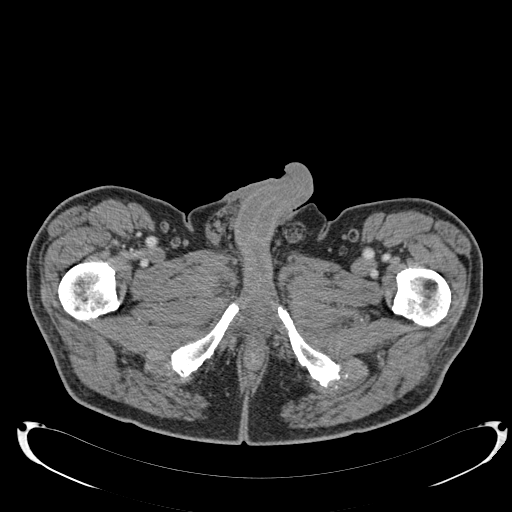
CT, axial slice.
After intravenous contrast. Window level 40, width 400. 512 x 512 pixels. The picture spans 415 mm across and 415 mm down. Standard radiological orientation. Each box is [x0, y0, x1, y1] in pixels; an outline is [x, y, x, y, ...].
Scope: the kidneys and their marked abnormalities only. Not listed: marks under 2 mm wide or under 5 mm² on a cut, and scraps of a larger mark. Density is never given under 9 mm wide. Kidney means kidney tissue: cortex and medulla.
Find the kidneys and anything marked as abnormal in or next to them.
No kidney is on this slice, which lies roughly 22 cm below the level of the kidneys.